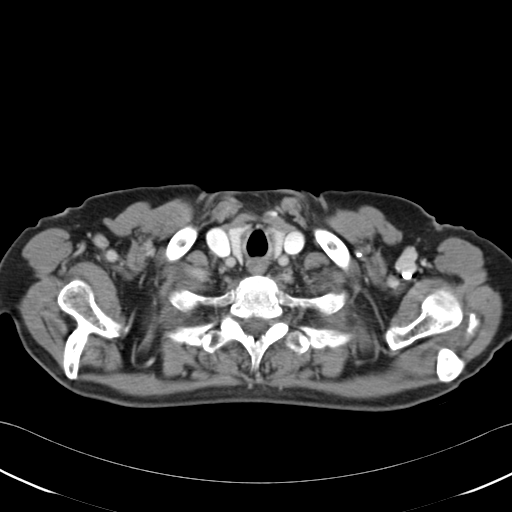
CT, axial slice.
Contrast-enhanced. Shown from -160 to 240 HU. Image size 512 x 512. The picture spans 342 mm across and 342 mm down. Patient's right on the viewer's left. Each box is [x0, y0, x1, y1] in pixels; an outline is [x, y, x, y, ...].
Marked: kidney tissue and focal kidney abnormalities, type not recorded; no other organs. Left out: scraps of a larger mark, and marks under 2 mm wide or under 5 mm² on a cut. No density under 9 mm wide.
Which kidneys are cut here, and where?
This slice is roughly 26 cm above the level of the kidneys and shows no kidney.
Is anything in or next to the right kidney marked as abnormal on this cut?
No.
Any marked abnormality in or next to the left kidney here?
No.